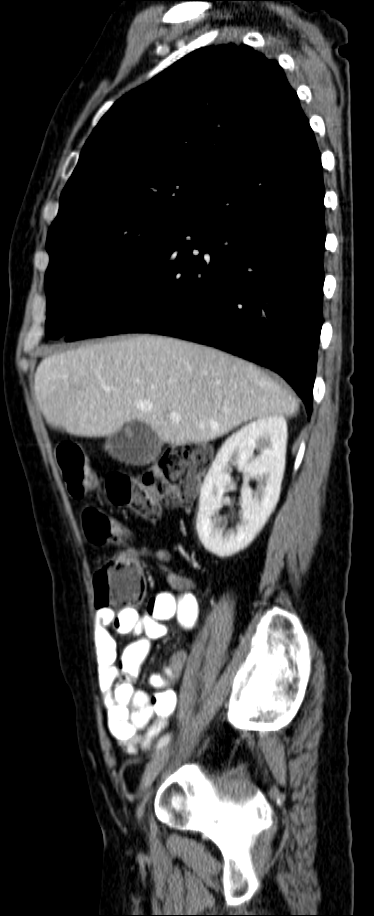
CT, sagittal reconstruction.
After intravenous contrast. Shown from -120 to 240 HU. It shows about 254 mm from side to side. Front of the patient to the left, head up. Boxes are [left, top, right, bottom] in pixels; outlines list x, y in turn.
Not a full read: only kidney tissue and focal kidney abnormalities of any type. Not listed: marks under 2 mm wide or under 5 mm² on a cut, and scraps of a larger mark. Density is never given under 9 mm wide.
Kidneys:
Right kidney tissue: outline [271, 415, 278, 415, 285, 419, 288, 434, 285, 468, 281, 482, 280, 498, 276, 503, 263, 529, 246, 548, 229, 556, 218, 556, 216, 554, 213, 554, 203, 545, 200, 541, 196, 527, 199, 509, 199, 500, 204, 477, 211, 468, 220, 448, 228, 437, 240, 428].
No focal abnormality is marked in the right kidney on this image.